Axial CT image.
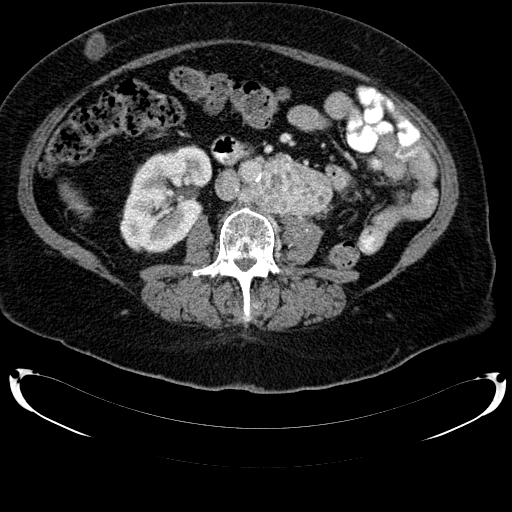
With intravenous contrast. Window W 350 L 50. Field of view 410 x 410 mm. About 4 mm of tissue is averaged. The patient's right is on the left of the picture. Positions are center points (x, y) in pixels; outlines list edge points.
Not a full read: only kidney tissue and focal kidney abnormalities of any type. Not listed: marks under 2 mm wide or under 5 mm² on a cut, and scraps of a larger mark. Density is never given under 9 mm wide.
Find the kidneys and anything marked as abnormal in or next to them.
Right kidney tissue: outline (183, 148) (196, 148) (206, 155) (211, 170) (210, 177) (208, 182) (199, 185) (189, 175) (180, 176) (178, 186) (178, 177) (170, 177) (165, 183) (167, 192) (167, 205) (167, 206) (169, 203) (169, 185) (172, 209) (173, 209) (181, 201) (190, 201) (199, 204) (201, 206) (201, 213) (195, 220) (193, 226) (169, 248) (161, 251) (154, 251) (148, 248) (136, 249) (126, 241) (124, 237) (123, 227) (123, 216) (126, 209) (126, 204) (128, 206) (129, 203) (133, 178) (134, 176) (136, 177) (137, 173) (138, 174) (142, 170) (142, 166) (144, 168) (149, 160) (158, 157) (153, 155) (176, 154). The left kidney is absent.
The right kidney shows no marked focal lesion here.